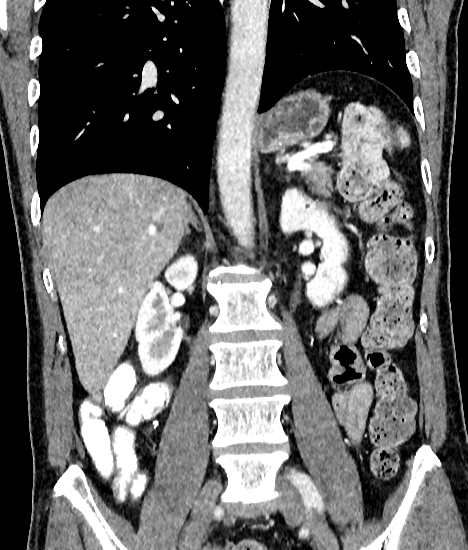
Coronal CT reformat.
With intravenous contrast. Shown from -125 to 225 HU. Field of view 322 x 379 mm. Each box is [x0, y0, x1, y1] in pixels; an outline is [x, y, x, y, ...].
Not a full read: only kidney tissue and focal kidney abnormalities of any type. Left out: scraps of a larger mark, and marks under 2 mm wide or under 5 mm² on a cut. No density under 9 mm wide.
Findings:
Right kidney tissue: in two parts, outline [157, 283, 161, 284, 166, 290, 169, 301, 173, 308, 175, 325, 177, 327, 181, 327, 182, 338, 178, 352, 170, 366, 159, 375, 150, 375, 144, 369, 143, 363, 138, 354, 137, 320, 138, 312, 140, 310, 144, 298, 152, 289, 153, 286] and outline [188, 258, 192, 259, 197, 266, 197, 273, 195, 275, 194, 283, 191, 286, 188, 287, 174, 286, 170, 283, 170, 281, 166, 277, 166, 272, 177, 261, 181, 259, 187, 259]. Left kidney tissue: outline [291, 190, 301, 193, 317, 207, 323, 209, 334, 221, 337, 231, 343, 237, 347, 245, 347, 254, 343, 262, 343, 270, 346, 275, 343, 288, 335, 294, 326, 305, 321, 307, 314, 305, 311, 302, 307, 295, 307, 285, 315, 276, 316, 270, 322, 262, 321, 250, 323, 243, 322, 240, 315, 235, 314, 232, 309, 230, 296, 230, 291, 233, 283, 232, 281, 226, 282, 201, 285, 193].
[{"finding": "focal lesion", "kidney": "left", "notes": "under 5 mm on this cut", "location": "[296, 185, 303, 193]"},
{"finding": "focal lesion", "kidney": "left", "notes": "smaller than 5 mm in this plane", "location": "[304, 203, 311, 209]"}]